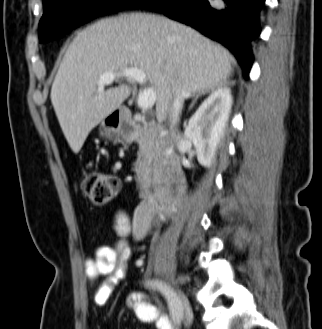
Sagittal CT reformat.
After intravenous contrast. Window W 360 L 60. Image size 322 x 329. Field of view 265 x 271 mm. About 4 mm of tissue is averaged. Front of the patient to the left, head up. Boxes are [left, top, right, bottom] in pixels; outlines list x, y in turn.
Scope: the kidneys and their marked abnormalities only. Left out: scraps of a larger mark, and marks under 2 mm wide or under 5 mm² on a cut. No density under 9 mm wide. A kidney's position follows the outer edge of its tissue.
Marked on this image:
The right renal parenchyma is at [184, 85, 234, 167].
No focal abnormality is recorded in the right kidney on this cut.